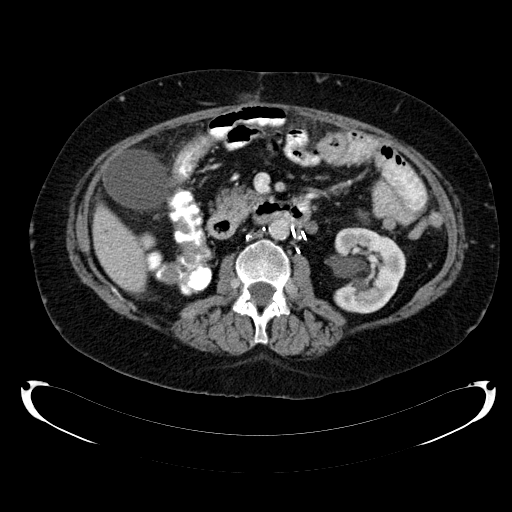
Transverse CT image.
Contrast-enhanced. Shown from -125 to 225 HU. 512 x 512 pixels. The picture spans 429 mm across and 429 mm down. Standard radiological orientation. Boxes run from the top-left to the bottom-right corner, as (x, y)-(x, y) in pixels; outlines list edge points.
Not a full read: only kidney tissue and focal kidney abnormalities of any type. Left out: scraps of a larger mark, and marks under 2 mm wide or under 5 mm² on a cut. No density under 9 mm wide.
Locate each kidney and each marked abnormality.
The right renal fossa holds no kidney. Left kidney tissue: outline (347, 228) (368, 229) (379, 235) (387, 236) (388, 238) (393, 240) (405, 254) (405, 274) (403, 275) (395, 294) (381, 309) (373, 311) (372, 313) (356, 313) (355, 311) (345, 310) (340, 308) (334, 300) (335, 291) (343, 288) (346, 285) (353, 286) (358, 292) (367, 291) (373, 288) (378, 273) (380, 272) (381, 267) (384, 263) (382, 256) (379, 253) (369, 251) (367, 248) (361, 246) (355, 248) (351, 253) (340, 254) (335, 248) (335, 239) (337, 238) (337, 235) (341, 230).
Marked area at the sinus of the left kidney, outline (332, 256) (335, 256) (337, 258) (348, 258) (349, 259) (353, 258) (356, 260) (364, 260) (365, 261) (365, 267) (359, 273) (365, 283) (364, 287) (363, 288) (355, 287) (353, 284) (353, 280) (349, 277) (347, 279) (340, 277) (338, 274) (338, 271) (332, 267) (330, 264) (330, 258); possibly part of the collecting system rather than a lesion; mean about 10 HU, hypodense to the adjacent parenchyma (100 HU).